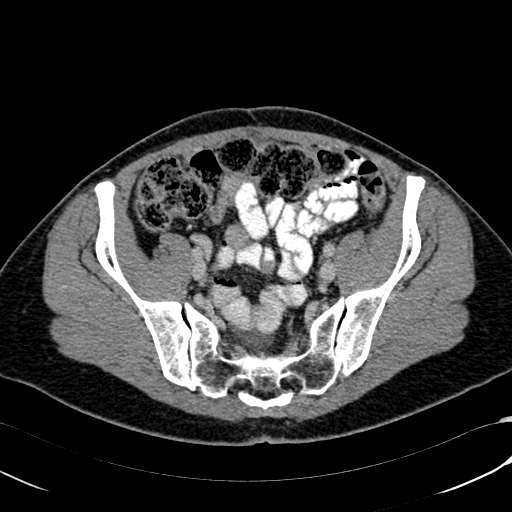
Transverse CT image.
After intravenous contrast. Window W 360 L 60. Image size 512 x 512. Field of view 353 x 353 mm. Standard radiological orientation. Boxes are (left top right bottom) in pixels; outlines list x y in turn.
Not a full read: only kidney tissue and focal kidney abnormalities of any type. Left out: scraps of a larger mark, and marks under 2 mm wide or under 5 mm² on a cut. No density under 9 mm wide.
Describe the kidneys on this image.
The slice lies below the level of the kidneys, by about 9 cm; no kidney tissue is cut.